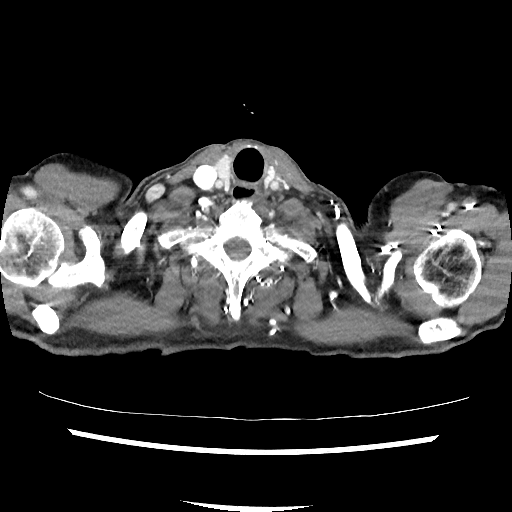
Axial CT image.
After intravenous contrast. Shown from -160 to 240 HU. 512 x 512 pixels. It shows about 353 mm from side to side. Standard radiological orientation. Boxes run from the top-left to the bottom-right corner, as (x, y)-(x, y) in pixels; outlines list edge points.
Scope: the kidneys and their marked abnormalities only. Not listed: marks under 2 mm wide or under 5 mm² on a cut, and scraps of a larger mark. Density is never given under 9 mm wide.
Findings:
No kidney is on this slice, which lies roughly 25 cm above the level of the kidneys.